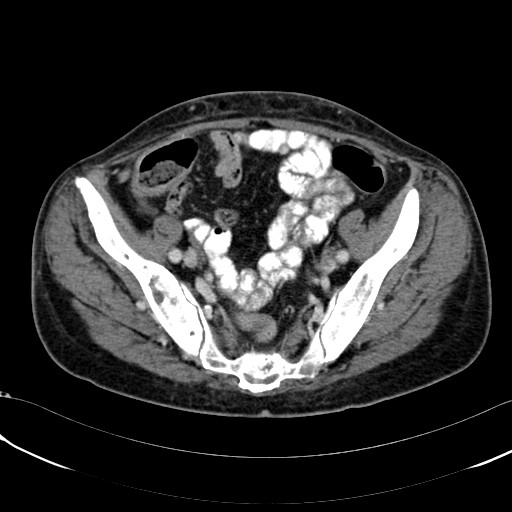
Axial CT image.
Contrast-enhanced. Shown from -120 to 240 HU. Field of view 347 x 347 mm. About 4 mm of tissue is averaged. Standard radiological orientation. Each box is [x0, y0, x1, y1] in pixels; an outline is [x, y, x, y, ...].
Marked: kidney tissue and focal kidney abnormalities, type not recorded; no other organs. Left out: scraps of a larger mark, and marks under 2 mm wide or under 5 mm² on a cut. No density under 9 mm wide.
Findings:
No kidney is on this slice, which lies about 8 cm below the level of the kidneys.